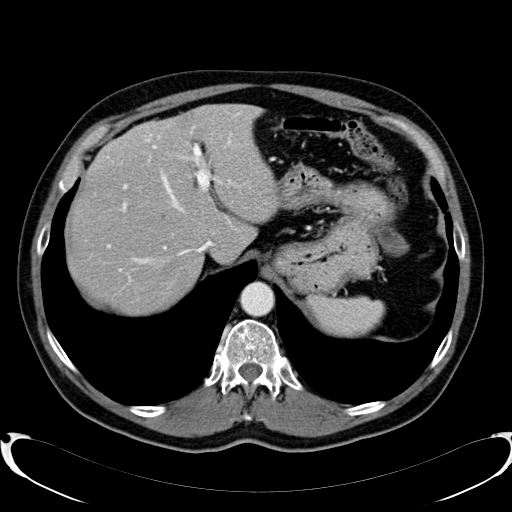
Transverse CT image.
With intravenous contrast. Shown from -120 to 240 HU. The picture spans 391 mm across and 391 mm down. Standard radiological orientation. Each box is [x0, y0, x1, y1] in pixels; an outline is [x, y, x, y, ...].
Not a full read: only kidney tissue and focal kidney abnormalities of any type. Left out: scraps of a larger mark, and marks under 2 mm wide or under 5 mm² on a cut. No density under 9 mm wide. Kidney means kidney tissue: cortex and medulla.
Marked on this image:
This slice is about 4 cm above the level of the kidney and shows no kidney.